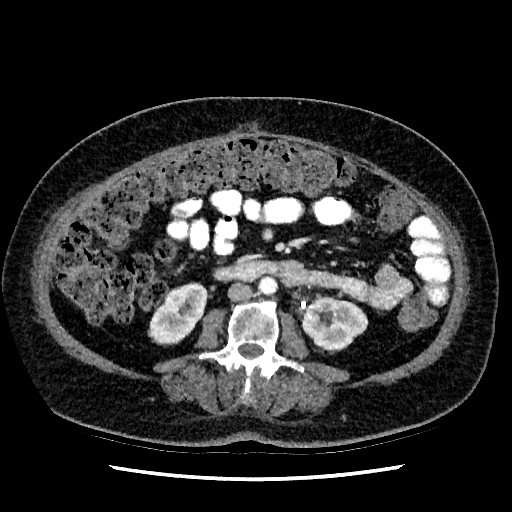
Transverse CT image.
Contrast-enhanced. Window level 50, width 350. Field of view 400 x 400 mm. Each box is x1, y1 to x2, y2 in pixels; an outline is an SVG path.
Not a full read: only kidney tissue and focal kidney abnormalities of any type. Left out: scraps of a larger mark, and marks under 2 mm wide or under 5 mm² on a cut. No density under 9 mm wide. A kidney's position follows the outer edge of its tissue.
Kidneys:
The right renal parenchyma is at x1=146 y1=282 x2=209 y2=346, cut through its lower pole. Left kidney x1=300 y1=296 x2=369 y2=353, cut through its lower pole.
No focal abnormality is marked in either kidney on this image.